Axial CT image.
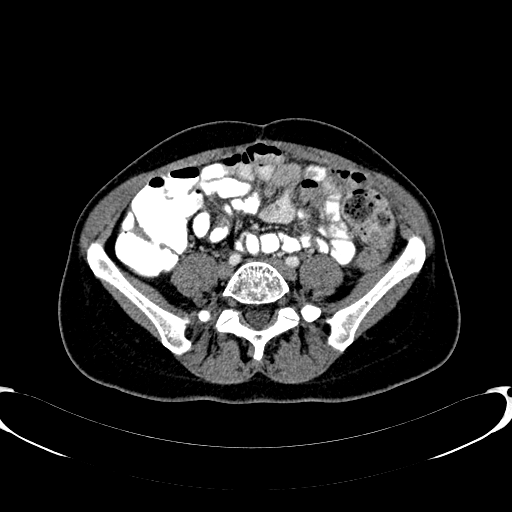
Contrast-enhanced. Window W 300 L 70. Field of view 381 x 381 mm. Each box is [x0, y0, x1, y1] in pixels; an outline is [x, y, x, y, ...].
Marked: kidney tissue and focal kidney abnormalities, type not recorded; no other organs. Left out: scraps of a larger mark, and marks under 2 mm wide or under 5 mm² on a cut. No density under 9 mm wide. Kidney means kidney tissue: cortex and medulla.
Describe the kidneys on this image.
No kidney is on this slice, which lies roughly 3 cm below the level of the kidneys.